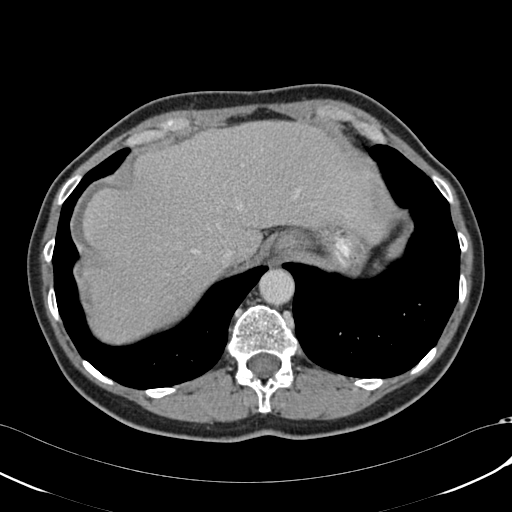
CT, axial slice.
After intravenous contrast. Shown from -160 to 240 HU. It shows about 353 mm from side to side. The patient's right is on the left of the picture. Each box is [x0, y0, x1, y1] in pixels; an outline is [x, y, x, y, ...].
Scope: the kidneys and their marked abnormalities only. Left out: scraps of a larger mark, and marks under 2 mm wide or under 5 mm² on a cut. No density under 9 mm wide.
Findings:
The slice lies above the level of the kidneys, by less than 3 cm; no kidney tissue is cut.